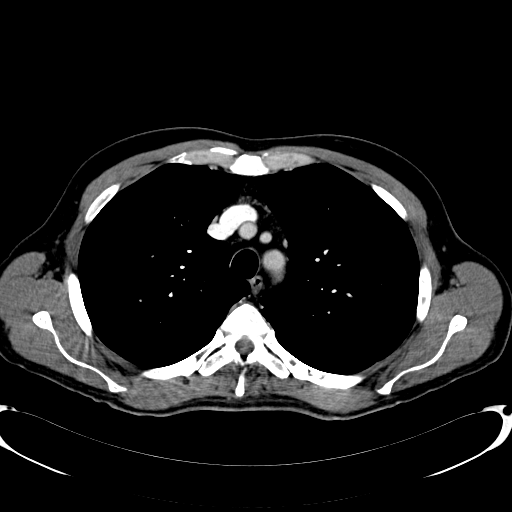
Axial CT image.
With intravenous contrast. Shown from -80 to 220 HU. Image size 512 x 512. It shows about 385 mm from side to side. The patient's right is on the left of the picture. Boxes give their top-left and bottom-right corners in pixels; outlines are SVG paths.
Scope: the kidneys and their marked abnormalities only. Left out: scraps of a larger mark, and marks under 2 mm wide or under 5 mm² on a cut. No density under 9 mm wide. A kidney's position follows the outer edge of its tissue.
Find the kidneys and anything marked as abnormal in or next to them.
The slice lies above the level of the kidneys, by roughly 24 cm; no kidney tissue is cut.